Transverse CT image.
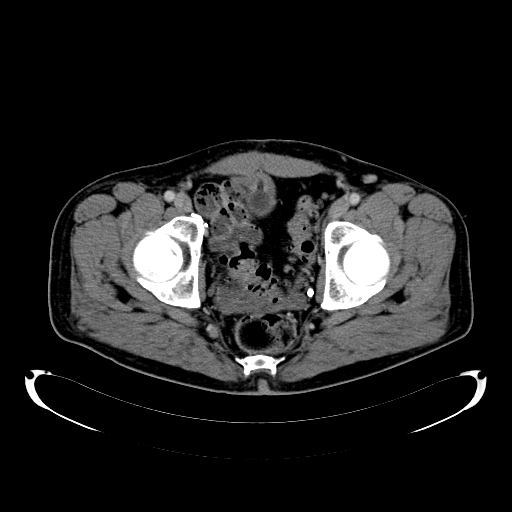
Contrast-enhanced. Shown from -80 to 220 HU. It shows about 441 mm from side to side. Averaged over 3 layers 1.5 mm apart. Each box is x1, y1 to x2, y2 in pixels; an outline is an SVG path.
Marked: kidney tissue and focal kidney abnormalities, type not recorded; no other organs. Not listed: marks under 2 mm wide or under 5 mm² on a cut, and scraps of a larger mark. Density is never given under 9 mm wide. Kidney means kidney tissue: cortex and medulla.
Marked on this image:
No kidney is on this slice, which lies about 14 cm below the level of the kidneys.